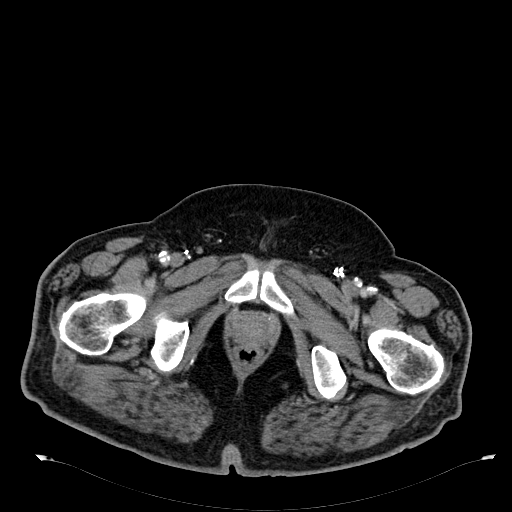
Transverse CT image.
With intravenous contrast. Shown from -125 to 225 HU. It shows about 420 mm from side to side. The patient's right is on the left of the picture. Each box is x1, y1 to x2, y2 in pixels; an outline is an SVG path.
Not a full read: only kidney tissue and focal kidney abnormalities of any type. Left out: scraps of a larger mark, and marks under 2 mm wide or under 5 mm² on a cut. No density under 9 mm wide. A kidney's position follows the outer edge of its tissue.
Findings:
No kidney is on this slice, which lies about 23 cm below the level of the kidneys.